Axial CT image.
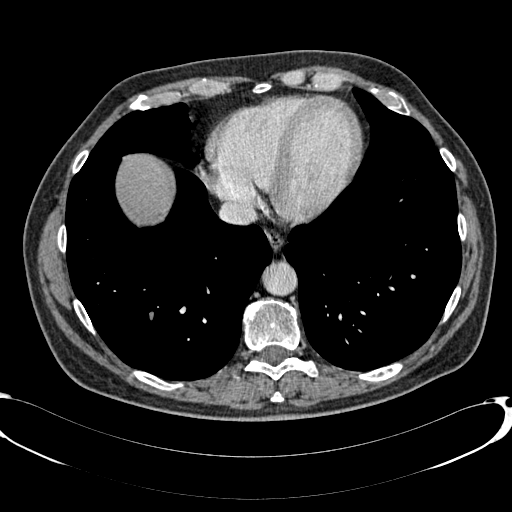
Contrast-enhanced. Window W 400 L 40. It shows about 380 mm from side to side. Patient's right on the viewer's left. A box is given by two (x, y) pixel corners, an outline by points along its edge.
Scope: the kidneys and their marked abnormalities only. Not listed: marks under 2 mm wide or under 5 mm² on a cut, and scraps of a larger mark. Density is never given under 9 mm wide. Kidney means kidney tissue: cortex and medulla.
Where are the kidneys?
The slice lies above the level of the kidneys, by roughly 4 cm; no kidney tissue is cut.
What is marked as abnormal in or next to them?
None.